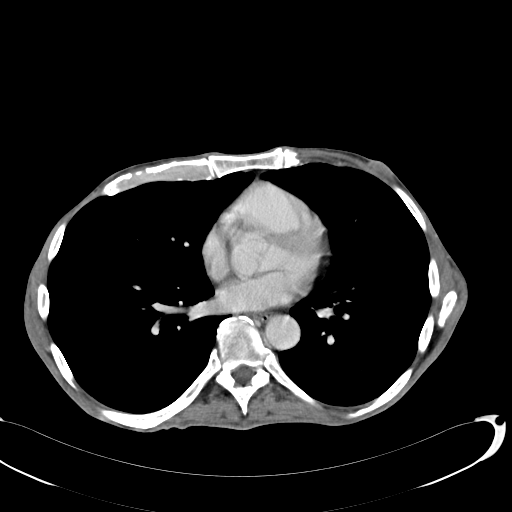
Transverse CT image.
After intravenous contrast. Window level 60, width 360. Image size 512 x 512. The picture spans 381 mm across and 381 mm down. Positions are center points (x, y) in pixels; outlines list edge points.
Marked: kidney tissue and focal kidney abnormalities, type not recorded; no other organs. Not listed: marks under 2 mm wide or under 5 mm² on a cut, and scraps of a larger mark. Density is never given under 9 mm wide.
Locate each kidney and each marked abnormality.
This slice is about 16 cm above the level of the kidney and shows no kidney.